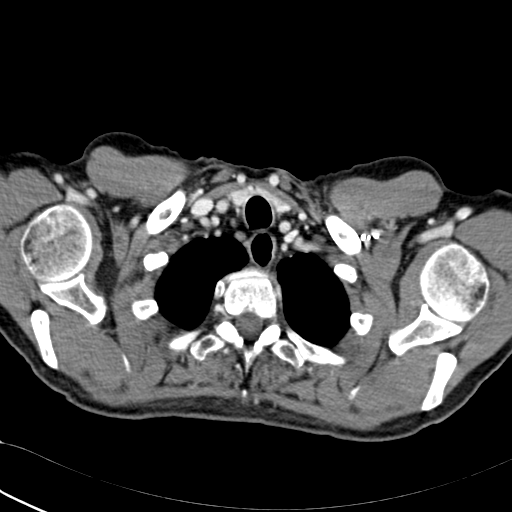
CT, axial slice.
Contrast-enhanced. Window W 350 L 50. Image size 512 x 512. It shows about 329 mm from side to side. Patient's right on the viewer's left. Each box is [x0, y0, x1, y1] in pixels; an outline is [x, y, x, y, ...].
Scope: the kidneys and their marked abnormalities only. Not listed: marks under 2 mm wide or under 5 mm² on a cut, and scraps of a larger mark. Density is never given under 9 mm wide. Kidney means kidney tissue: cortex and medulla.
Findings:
This slice is about 26 cm above the level of the kidney and shows no kidney.